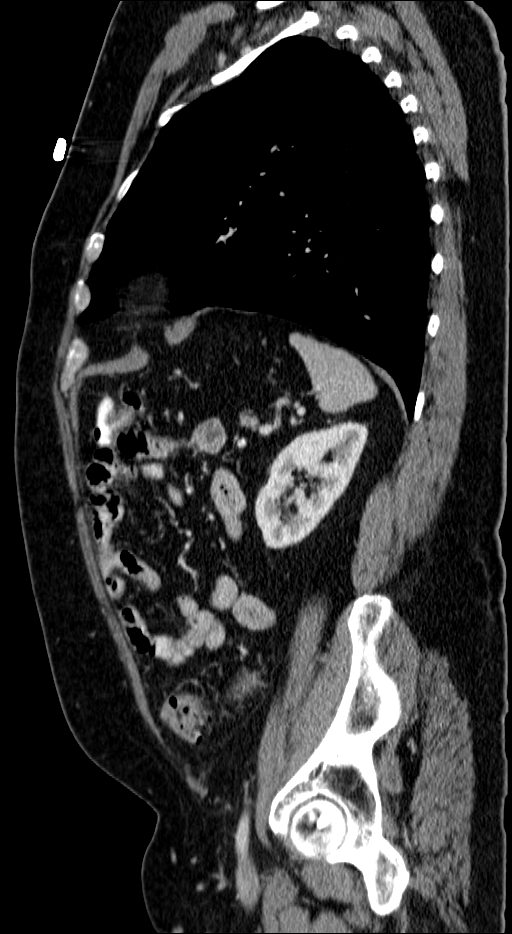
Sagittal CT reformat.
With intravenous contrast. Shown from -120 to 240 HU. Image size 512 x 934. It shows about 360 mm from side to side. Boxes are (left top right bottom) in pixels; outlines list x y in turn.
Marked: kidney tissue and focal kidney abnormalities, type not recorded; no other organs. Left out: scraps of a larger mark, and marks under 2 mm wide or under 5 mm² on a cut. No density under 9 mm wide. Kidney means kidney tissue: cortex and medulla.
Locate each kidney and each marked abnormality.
Left kidney (253 419 369 550).
The left kidney shows no marked focal lesion here.